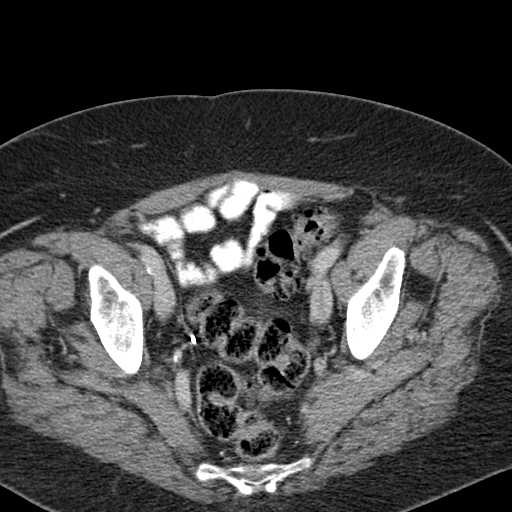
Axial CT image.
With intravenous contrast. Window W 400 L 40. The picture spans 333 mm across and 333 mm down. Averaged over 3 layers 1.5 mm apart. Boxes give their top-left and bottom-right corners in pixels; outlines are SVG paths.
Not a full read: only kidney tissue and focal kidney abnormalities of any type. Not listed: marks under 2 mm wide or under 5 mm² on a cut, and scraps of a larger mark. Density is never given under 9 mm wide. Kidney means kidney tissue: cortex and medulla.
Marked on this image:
The slice lies below the level of the kidneys, by roughly 12 cm; no kidney tissue is cut.